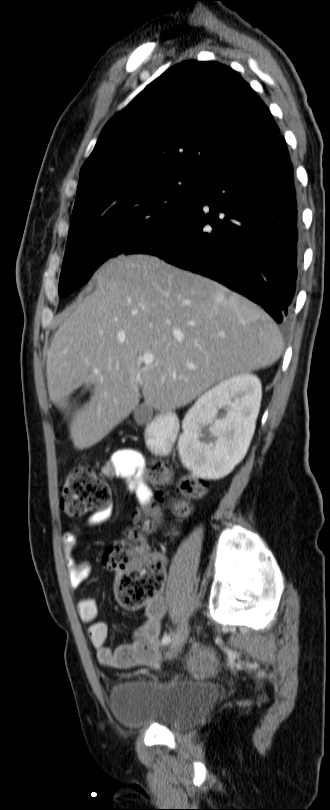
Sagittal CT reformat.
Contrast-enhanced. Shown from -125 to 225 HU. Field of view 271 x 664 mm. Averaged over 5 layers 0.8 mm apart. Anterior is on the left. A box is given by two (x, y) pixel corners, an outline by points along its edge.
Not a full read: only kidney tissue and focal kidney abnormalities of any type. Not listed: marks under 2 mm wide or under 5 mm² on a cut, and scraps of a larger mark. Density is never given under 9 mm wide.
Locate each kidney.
Right kidney tissue: outline (240, 375) (255, 376) (262, 386) (262, 397) (260, 407) (258, 409) (258, 416) (255, 423) (255, 431) (250, 442) (249, 448) (241, 461) (229, 474) (220, 479) (200, 478) (193, 474) (187, 468) (180, 455) (179, 441) (183, 431) (184, 419) (191, 407) (212, 388) (225, 380).
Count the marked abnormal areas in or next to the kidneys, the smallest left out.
None.
The right kidney shows no marked focal abnormality here.